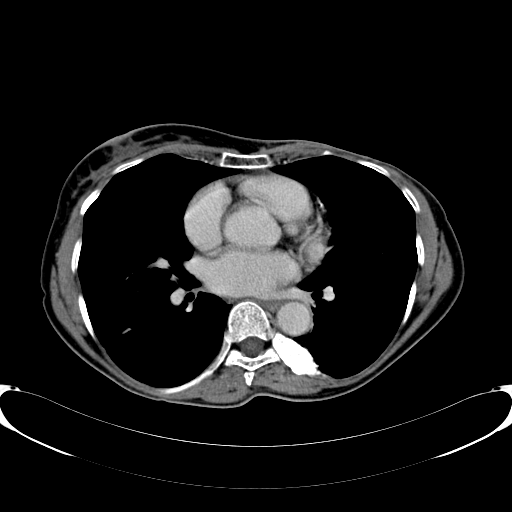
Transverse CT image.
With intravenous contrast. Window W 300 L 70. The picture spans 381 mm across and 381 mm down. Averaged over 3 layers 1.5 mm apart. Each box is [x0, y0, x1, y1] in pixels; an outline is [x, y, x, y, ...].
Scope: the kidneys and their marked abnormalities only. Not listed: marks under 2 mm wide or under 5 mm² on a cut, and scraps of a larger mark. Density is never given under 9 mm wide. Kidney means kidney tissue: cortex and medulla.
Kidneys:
This slice is roughly 10 cm above the level of the kidneys and shows no kidney.